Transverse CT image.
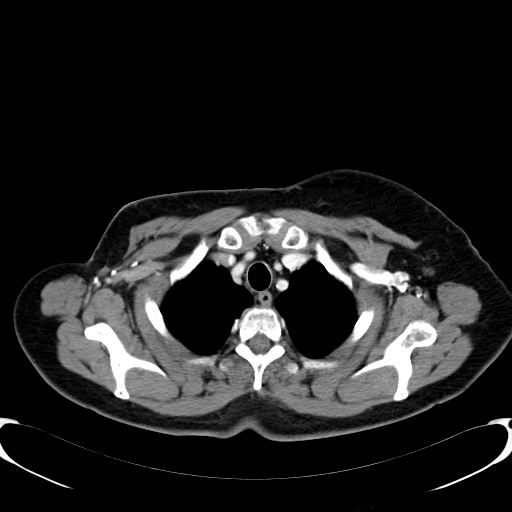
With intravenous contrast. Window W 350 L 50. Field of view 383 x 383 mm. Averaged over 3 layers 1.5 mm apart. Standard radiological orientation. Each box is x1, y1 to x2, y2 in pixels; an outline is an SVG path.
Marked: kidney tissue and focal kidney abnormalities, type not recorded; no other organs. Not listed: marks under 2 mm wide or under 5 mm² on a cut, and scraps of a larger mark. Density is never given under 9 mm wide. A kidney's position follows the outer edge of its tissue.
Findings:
This slice is roughly 24 cm above the level of the kidneys and shows no kidney.